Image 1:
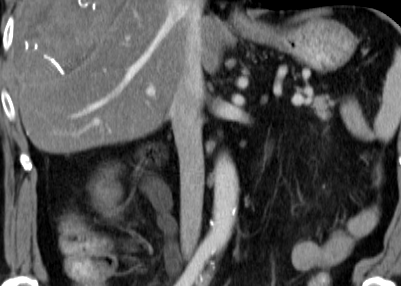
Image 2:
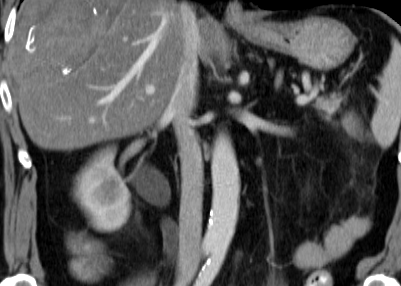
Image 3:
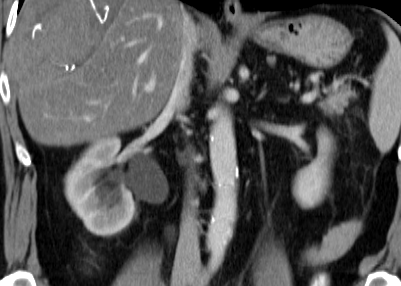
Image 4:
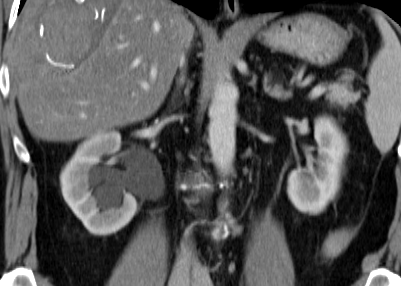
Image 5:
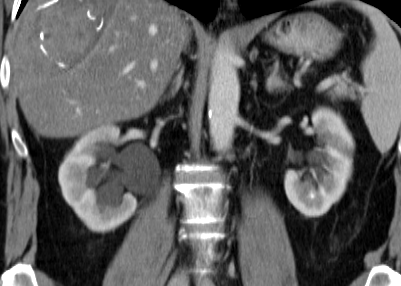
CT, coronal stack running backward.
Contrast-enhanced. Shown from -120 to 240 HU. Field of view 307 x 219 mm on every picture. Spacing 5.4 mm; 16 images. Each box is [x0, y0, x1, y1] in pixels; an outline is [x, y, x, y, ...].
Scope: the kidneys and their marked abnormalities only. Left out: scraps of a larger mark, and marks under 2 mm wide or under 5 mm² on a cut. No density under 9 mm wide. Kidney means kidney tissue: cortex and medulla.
Right kidney: first seen on image 1. The left kidney comes into view on image 3. Image 5: right kidney [57, 123, 139, 234] and left kidney outline [319, 108, 328, 108, 333, 110, 339, 114, 344, 121, 353, 138, 354, 146, 351, 147, 347, 144, 343, 144, 338, 149, 346, 158, 353, 159, 353, 168, 351, 176, 347, 182, 345, 191, 341, 199, 334, 204, 324, 215, 316, 219, 308, 219, 302, 215, 290, 202, 286, 195, 284, 179, 286, 172, 288, 170, 294, 170, 302, 173, 303, 179, 313, 180, 318, 175, 318, 171, 322, 169, 322, 164, 326, 156, 325, 147, 323, 143, 320, 141, 319, 135, 312, 121, 313, 112]. The left kidney shows a focal abnormality that goes on past image 5.
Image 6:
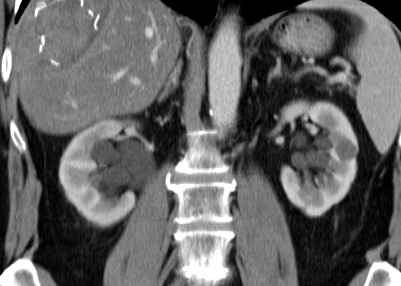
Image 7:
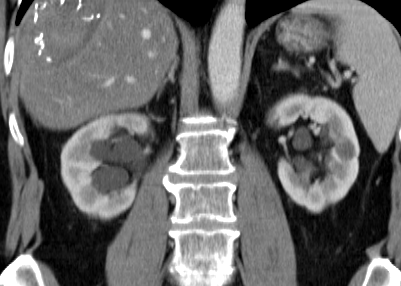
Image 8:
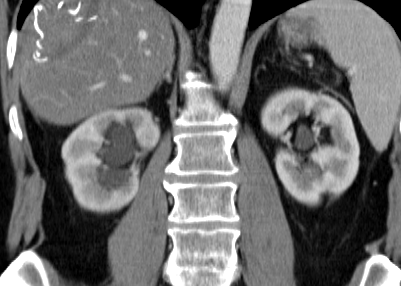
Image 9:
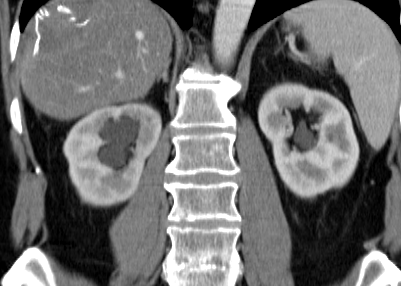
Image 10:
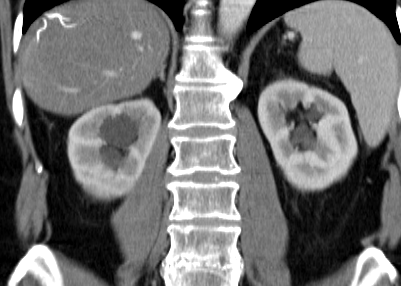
On image 7, right kidney [59, 112, 151, 222] and left kidney [266, 92, 362, 215]. Focal abnormality of the left kidney, anterolateral part, at the junction of the lower pole and interpolar region, 18 by 18 mm, on images 5 to 8, widest on image 6 at [333, 138, 358, 164]; mean about 30 HU, lower than the kidney tissue beside it (about 85 HU).
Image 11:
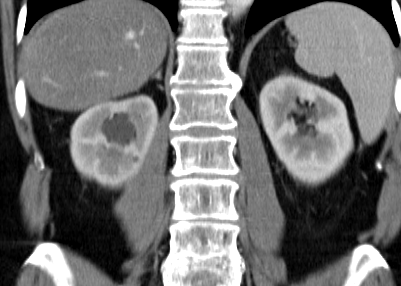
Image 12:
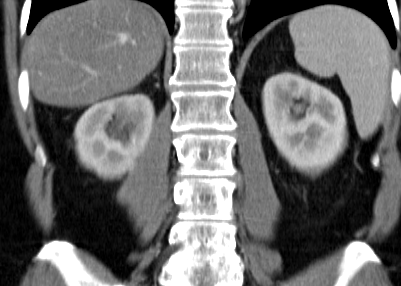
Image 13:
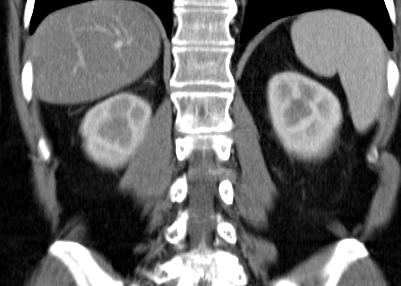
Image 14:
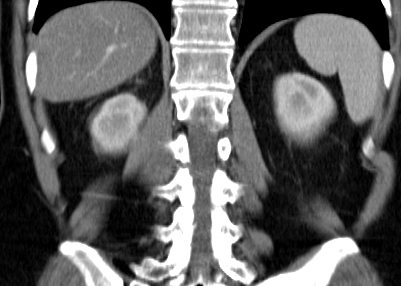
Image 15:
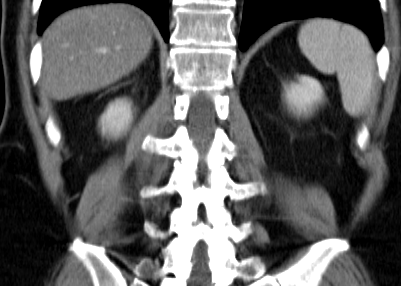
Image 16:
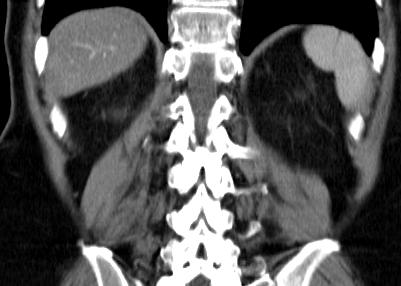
On image 15, right kidney [97, 96, 135, 139] and left kidney [281, 73, 326, 118]. 5 by 4 mm focal abnormality of the right kidney, posteromedial part, at the junction of the interpolar region and upper pole, seen on image 11, [132, 155, 140, 163]. The left kidney ends on image 15. Right kidney: last seen on image 15.
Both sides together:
The right kidney measures about 13 cm from pole to pole (tissue volume about 180 mL), with one marked focal abnormality.
The left kidney measures about 12.5 cm from pole to pole (tissue volume about 190 mL), with one marked focal abnormality.